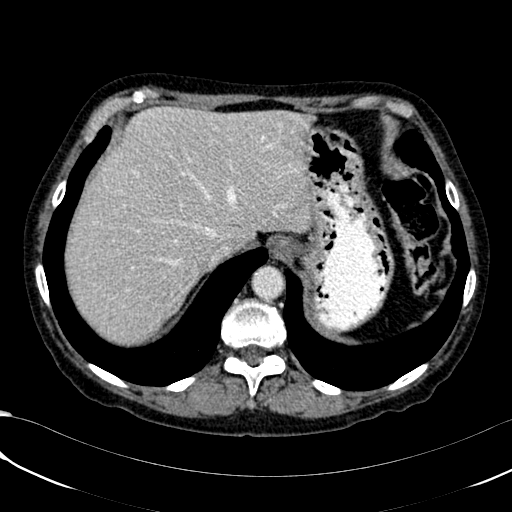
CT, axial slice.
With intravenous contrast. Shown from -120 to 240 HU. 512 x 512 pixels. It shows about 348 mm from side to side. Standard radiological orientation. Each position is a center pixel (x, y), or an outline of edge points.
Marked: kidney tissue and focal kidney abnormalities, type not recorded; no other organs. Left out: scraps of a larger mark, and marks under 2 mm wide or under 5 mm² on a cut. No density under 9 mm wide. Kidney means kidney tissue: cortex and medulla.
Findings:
The slice lies above the level of the kidneys, by about 3 cm; no kidney tissue is cut.